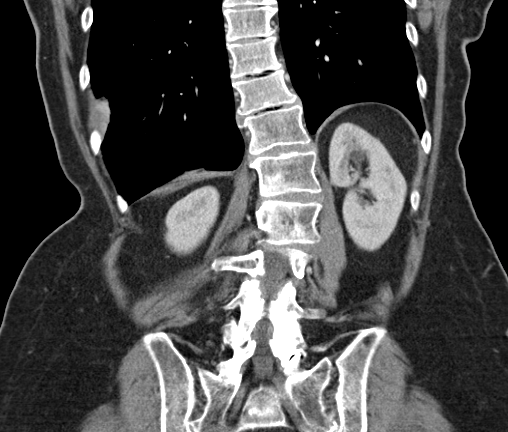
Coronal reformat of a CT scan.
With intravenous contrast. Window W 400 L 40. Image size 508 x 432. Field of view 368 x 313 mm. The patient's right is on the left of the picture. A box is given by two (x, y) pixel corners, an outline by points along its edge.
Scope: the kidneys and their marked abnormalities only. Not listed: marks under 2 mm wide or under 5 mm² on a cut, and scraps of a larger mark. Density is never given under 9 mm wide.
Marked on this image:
Right kidney (161, 183)-(222, 256). Left kidney (327, 120)-(410, 252).
No lesion is recorded in either kidney on this cut.